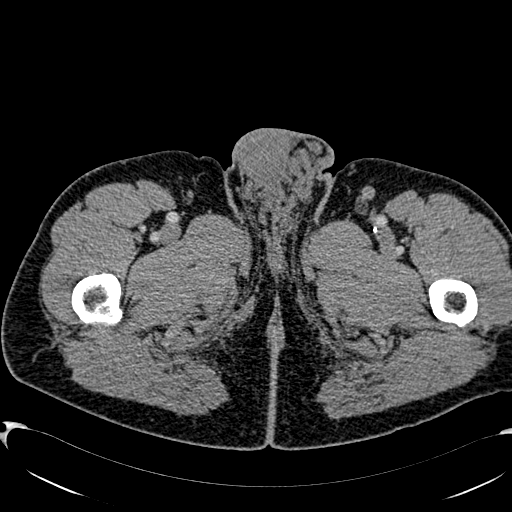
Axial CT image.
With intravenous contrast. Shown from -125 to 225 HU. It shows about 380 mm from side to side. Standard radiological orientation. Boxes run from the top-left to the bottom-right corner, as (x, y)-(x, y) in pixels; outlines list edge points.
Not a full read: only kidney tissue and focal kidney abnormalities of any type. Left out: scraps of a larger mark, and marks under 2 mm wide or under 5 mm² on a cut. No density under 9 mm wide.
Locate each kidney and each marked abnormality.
This slice is roughly 27 cm below the level of the kidney and shows no kidney.